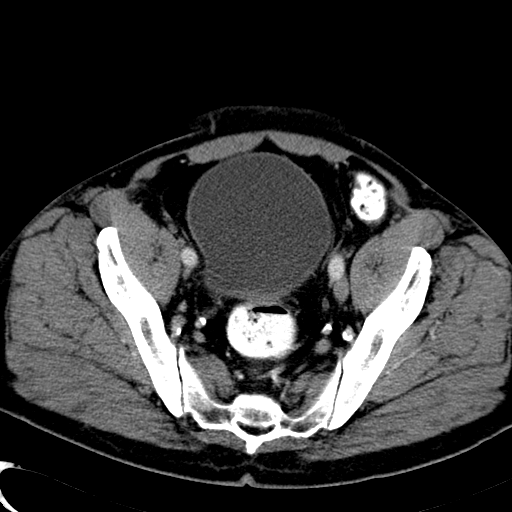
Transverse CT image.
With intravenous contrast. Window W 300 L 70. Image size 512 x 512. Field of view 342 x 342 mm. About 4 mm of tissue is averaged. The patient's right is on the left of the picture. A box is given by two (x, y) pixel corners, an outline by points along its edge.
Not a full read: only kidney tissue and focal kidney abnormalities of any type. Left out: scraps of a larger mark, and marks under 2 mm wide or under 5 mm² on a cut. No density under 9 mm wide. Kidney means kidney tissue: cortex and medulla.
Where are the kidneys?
No kidney is on this slice, which lies about 10 cm below the level of the kidneys.
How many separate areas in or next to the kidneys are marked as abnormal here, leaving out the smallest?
None.